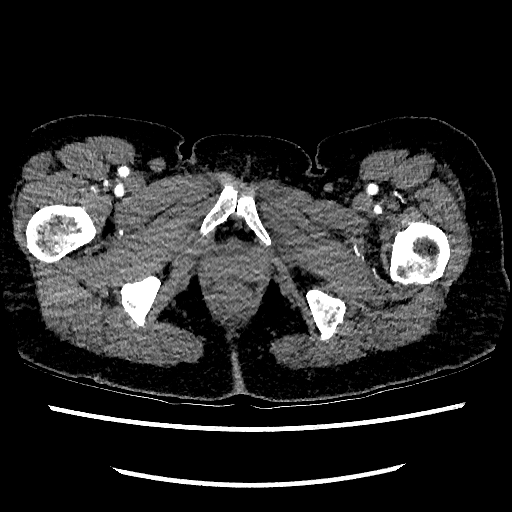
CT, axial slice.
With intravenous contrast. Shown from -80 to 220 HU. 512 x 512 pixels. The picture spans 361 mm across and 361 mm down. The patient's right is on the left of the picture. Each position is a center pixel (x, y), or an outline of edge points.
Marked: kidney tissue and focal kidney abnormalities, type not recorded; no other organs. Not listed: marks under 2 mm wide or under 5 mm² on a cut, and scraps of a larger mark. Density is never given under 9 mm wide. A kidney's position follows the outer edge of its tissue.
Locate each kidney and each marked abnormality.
No kidney is on this slice, which lies roughly 18 cm below the level of the kidneys.